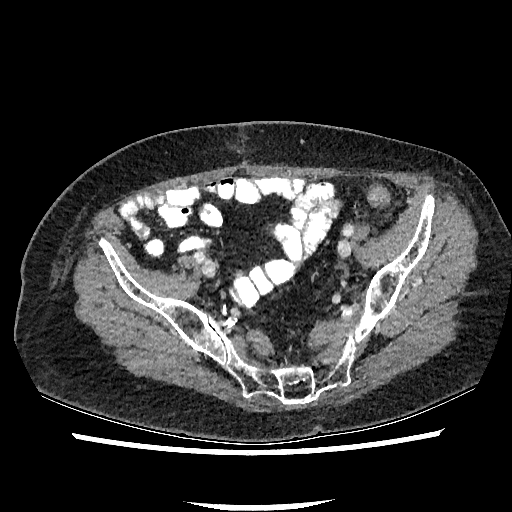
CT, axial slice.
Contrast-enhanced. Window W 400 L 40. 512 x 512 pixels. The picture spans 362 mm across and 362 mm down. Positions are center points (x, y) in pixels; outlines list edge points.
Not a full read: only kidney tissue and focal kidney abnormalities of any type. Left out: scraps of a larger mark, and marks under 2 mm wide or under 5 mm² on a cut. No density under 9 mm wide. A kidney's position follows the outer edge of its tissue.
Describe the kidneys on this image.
This slice is roughly 9 cm below the level of the kidneys and shows no kidney.